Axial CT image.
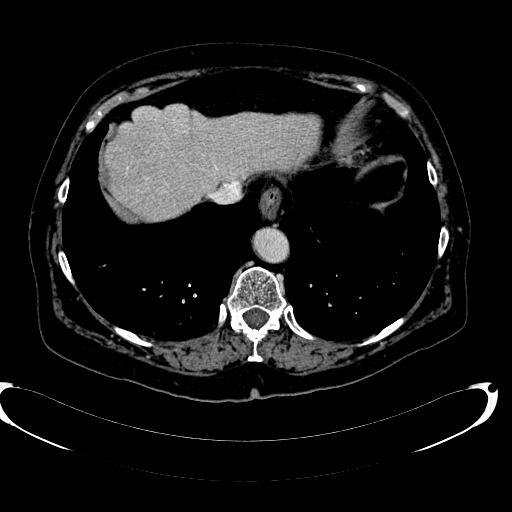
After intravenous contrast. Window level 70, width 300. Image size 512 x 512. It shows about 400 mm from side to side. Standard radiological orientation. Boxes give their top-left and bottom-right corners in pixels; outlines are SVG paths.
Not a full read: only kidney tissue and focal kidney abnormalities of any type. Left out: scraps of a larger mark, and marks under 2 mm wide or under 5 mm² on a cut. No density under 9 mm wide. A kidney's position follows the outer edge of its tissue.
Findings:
The slice lies above the level of the kidneys, by roughly 5 cm; no kidney tissue is cut.